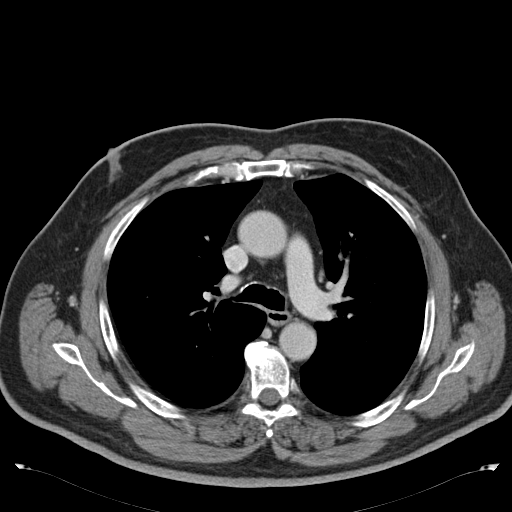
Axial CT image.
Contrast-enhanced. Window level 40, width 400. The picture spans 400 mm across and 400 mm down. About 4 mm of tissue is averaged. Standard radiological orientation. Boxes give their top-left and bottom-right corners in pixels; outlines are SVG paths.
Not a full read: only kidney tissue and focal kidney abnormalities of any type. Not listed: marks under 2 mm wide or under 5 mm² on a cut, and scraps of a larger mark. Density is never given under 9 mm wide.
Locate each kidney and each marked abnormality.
This slice is roughly 17 cm above the level of the kidneys and shows no kidney.